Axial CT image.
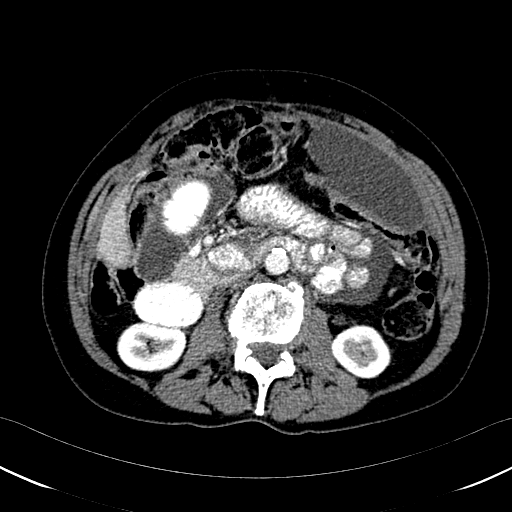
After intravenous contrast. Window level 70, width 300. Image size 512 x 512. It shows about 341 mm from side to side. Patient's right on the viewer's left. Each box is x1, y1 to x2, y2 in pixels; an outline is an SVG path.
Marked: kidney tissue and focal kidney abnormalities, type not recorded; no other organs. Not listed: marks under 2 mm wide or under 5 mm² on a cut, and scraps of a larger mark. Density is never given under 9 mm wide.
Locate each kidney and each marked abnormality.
Right kidney x1=116 y1=323 x2=187 y2=372, cut through its lower third. Left kidney x1=330 y1=324 x2=392 y2=380; the slice crosses its lower third.
No focal abnormality is marked in either kidney on this image.